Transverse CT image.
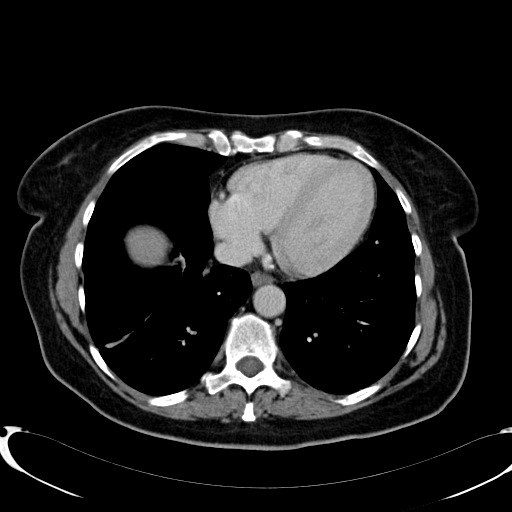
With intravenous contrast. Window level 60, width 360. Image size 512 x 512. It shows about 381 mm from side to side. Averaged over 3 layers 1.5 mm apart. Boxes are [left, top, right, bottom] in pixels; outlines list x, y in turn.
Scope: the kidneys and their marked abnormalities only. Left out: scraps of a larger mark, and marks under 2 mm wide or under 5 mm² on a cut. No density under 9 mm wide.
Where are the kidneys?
The slice lies above the level of the kidneys, by about 6 cm; no kidney tissue is cut.
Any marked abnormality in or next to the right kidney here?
No.
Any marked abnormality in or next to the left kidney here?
No.